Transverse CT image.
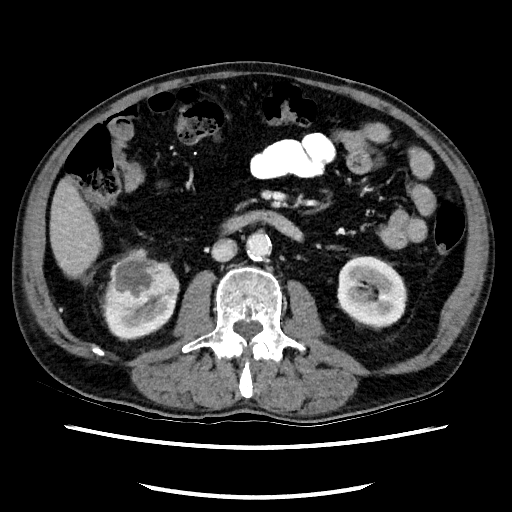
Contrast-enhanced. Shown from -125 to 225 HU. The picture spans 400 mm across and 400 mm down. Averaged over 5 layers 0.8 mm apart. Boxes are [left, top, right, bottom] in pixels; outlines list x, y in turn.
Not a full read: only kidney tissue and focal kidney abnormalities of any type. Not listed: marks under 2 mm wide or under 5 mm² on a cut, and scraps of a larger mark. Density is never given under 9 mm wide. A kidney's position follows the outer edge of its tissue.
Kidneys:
Right kidney tissue: outline [139, 251, 144, 251, 142, 253, 145, 256, 142, 258, 143, 258, 162, 263, 174, 272, 179, 284, 179, 292, 177, 295, 177, 300, 175, 301, 175, 306, 172, 315, 160, 328, 156, 329, 154, 332, 142, 335, 141, 337, 134, 339, 120, 339, 117, 335, 111, 332, 105, 315, 106, 302, 108, 301, 109, 282, 111, 282, 111, 270, 112, 266, 121, 262, 116, 271, 116, 289, 122, 293, 128, 290, 135, 297, 137, 297, 140, 294, 140, 292, 147, 290, 150, 287, 153, 280, 152, 276, 146, 270, 147, 262, 140, 260, 132, 260, 125, 262, 126, 260, 123, 258, 136, 255, 137, 255, 134, 252, 139, 253], at the level of its lower pole. The left renal parenchyma is at [336, 254, 408, 328]; the slice crosses its lower pole.
32 x 29 mm focal lesion of the right kidney, anterior part, at [115, 259, 154, 298]; average density 25 HU, lower than the kidney tissue beside it (about 130 HU).
The left kidney shows no marked focal lesion here.